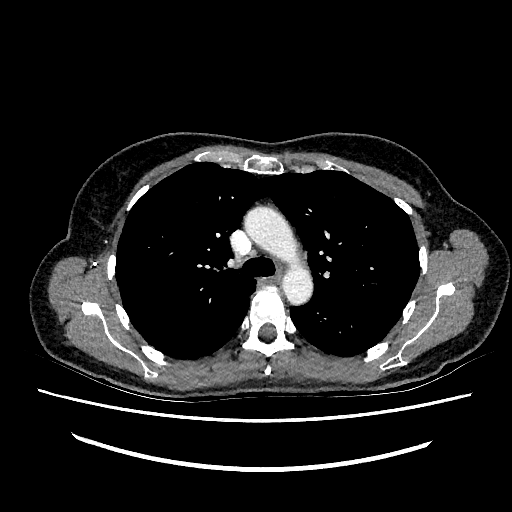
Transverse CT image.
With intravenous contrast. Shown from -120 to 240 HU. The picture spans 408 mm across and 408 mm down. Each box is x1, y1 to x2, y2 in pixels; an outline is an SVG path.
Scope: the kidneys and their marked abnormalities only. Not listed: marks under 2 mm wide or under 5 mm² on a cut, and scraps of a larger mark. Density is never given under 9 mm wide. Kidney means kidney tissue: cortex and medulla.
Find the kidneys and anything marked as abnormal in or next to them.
This slice is about 18 cm above the level of the kidneys and shows no kidney.